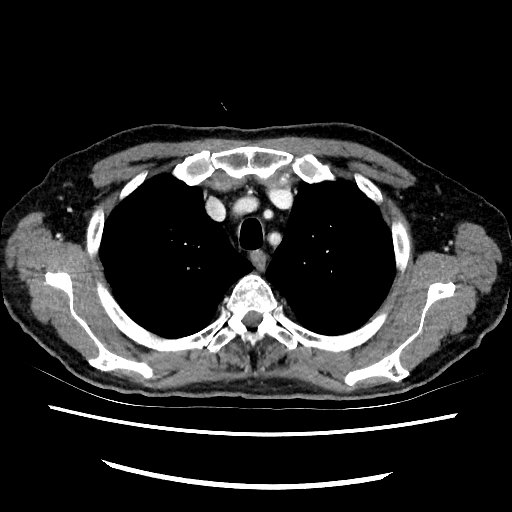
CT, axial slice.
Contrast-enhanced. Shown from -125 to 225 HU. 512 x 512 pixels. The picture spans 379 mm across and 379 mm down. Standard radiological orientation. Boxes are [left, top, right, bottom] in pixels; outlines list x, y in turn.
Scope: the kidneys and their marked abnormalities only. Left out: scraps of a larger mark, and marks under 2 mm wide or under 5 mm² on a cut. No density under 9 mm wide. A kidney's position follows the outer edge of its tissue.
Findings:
The slice lies above the level of the kidneys, by about 24 cm; no kidney tissue is cut.